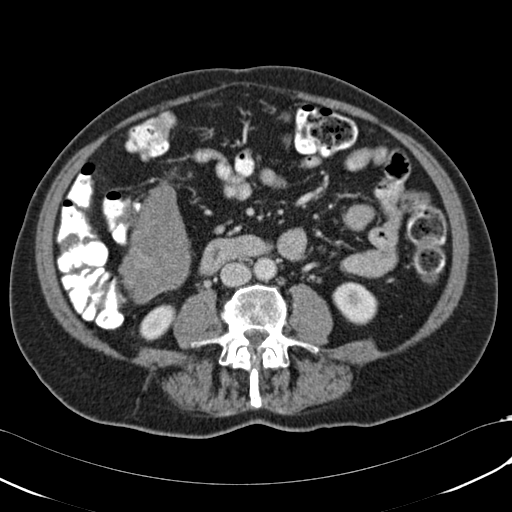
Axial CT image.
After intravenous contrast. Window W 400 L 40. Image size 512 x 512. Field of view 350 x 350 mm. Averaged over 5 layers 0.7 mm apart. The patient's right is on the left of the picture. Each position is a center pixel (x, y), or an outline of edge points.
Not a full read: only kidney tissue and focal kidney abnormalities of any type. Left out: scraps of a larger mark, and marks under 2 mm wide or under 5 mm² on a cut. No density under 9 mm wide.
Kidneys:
Right kidney tissue: outline (169, 305) (173, 308) (174, 316) (173, 320) (168, 326) (165, 332) (155, 340) (149, 340) (144, 337) (140, 331) (142, 320) (144, 318) (146, 318) (152, 311) (159, 307) (164, 307), at the level of its lower pole. Left kidney tissue: outline (346, 283) (353, 283) (363, 287) (364, 289) (370, 292) (376, 301) (377, 312) (369, 321) (365, 323) (353, 323) (340, 311) (334, 302) (334, 292), cut through its lower pole.
No abnormality is recorded in either kidney on this cut.